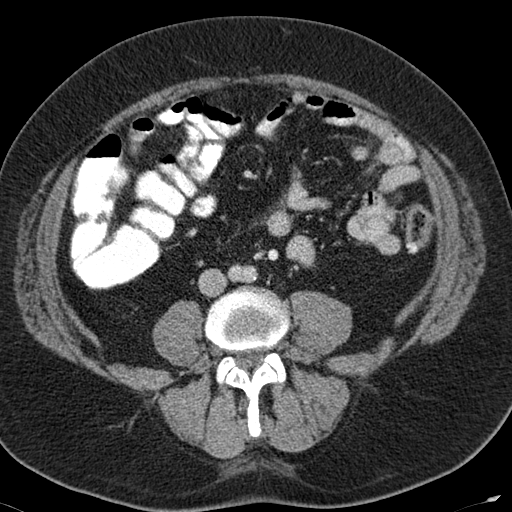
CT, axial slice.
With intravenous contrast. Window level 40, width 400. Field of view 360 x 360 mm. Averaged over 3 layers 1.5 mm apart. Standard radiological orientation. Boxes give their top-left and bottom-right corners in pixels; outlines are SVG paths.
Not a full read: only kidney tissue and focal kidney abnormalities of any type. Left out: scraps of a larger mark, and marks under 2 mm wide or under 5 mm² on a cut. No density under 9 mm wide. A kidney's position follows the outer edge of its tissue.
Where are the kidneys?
The slice lies below the level of the kidneys, by less than 3 cm; no kidney tissue is cut.
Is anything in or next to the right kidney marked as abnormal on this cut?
No.
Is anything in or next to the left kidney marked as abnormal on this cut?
No.